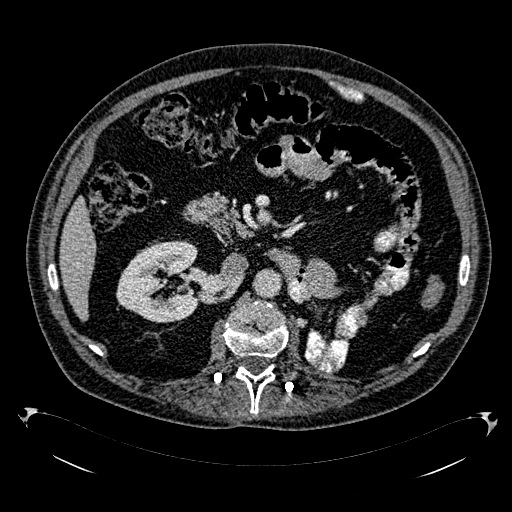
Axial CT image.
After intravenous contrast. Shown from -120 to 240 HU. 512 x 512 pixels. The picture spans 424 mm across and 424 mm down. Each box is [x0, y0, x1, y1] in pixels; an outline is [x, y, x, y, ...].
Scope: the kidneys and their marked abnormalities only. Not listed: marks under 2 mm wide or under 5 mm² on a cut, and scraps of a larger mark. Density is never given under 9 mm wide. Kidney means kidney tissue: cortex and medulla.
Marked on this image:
Right kidney tissue: outline [163, 243, 188, 244, 195, 247, 196, 249, 196, 256, 193, 262, 183, 272, 175, 275, 168, 275, 163, 269, 157, 274, 161, 280, 159, 288, 153, 292, 153, 295, 157, 299, 165, 300, 174, 295, 191, 293, 194, 295, 196, 300, 196, 307, 189, 316, 171, 322, 157, 322, 148, 320, 141, 316, 131, 313, 119, 301, 118, 302, 118, 288, 121, 278, 128, 266, 136, 257, 146, 250, 157, 244]; the slice crosses its interpolar region. The left renal fossa holds no kidney.
No focal abnormality is recorded in the right kidney on this cut.